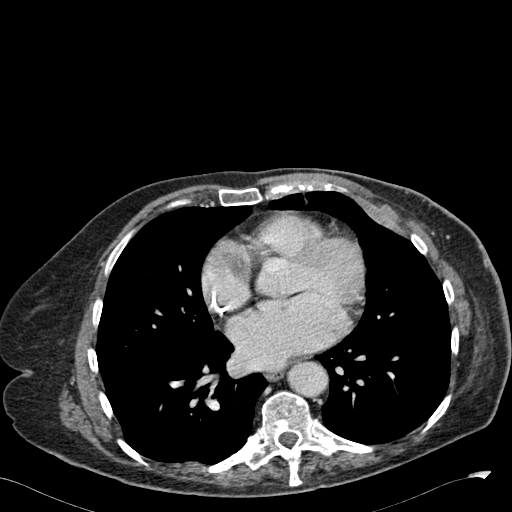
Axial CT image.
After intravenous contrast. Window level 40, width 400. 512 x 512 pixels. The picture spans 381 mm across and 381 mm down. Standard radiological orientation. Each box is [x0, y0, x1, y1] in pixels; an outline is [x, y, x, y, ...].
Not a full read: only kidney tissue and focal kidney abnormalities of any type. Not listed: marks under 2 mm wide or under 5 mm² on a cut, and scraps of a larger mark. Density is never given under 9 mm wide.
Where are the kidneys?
No kidney is on this slice, which lies about 7 cm above the level of the kidneys.
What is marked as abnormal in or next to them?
None.